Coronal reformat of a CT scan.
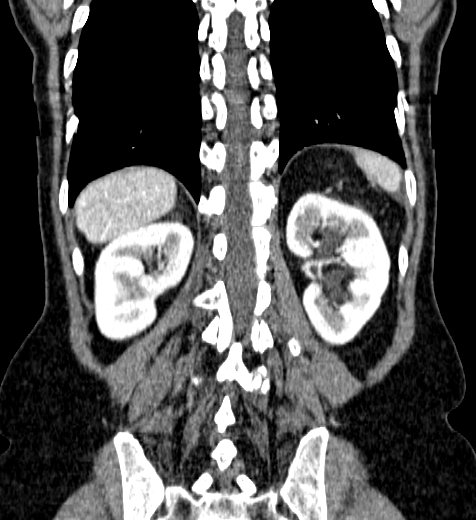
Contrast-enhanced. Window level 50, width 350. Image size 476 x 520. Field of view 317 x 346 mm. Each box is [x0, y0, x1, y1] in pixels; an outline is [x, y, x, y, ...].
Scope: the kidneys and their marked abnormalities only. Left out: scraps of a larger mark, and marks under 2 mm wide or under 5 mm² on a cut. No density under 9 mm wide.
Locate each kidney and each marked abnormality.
Right kidney tissue: outline [158, 223, 182, 223, 189, 228, 193, 242, 185, 272, 178, 284, 174, 284, 169, 288, 164, 288, 158, 294, 154, 309, 156, 311, 155, 320, 151, 322, 147, 327, 142, 329, 139, 333, 130, 338, 109, 338, 103, 335, 102, 333, 97, 315, 97, 308, 94, 302, 94, 277, 96, 268, 100, 260, 102, 248, 111, 243, 115, 239, 118, 239, 133, 230, 137, 230, 141, 227, 149, 227, 151, 225, 156, 225]. Left kidney tissue: outline [311, 192, 314, 194, 321, 194, 323, 196, 327, 196, 329, 198, 338, 200, 347, 205, 353, 205, 358, 209, 363, 210, 366, 214, 368, 214, 377, 225, 378, 231, 384, 242, 390, 259, 390, 273, 388, 275, 388, 282, 378, 308, 372, 317, 364, 324, 364, 326, 361, 328, 357, 335, 343, 345, 332, 345, 319, 335, 313, 326, 313, 323, 303, 304, 304, 291, 310, 284, 317, 284, 320, 286, 322, 288, 322, 293, 325, 298, 330, 300, 330, 302, 337, 308, 339, 307, 343, 298, 350, 290, 352, 277, 354, 274, 350, 272, 345, 264, 343, 259, 341, 242, 336, 234, 336, 231, 317, 230, 312, 238, 312, 250, 310, 254, 306, 257, 300, 257, 296, 254, 290, 248, 286, 241, 288, 218, 291, 210, 294, 208, 297, 201, 302, 196].
No focal abnormality is marked in either kidney on this image.